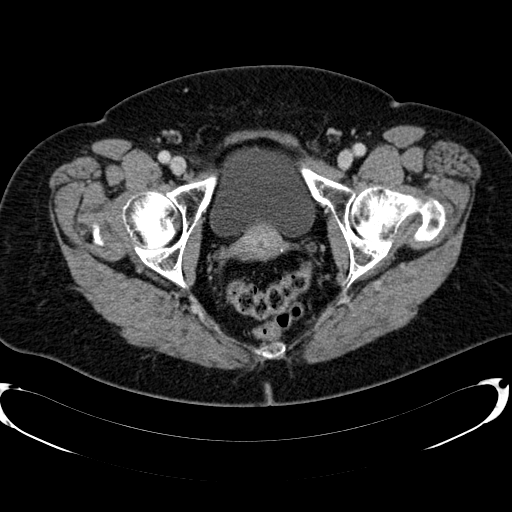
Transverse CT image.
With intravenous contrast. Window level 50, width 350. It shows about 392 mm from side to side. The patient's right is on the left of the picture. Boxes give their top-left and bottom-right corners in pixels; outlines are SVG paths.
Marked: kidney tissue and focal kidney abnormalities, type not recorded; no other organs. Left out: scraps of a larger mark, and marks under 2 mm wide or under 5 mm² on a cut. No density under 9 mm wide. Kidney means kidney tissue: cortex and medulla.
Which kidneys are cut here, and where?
This slice is roughly 16 cm below the level of the kidneys and shows no kidney.
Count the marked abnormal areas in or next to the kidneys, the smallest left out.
None.